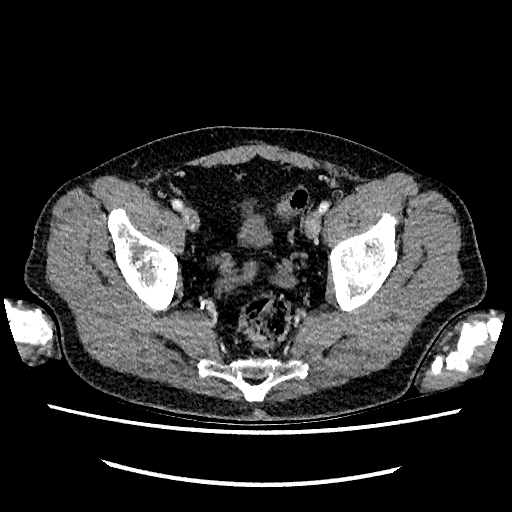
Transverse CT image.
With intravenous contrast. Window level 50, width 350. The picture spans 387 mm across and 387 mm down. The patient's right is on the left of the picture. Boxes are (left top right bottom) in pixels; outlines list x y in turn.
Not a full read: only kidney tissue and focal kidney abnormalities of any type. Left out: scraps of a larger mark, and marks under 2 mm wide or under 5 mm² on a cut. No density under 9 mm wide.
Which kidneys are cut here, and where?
The slice lies below the level of the kidney, by roughly 15 cm; no kidney tissue is cut.
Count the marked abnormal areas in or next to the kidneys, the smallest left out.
None.